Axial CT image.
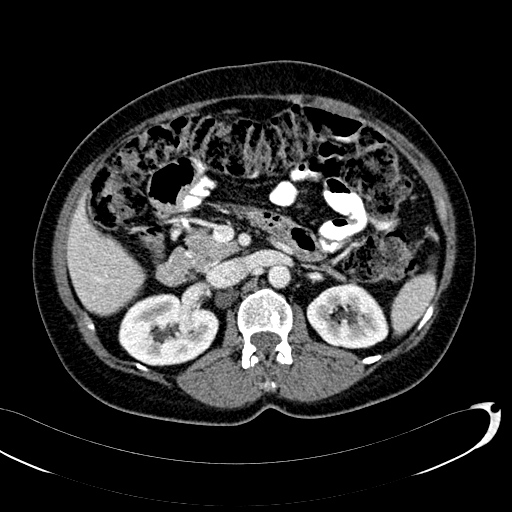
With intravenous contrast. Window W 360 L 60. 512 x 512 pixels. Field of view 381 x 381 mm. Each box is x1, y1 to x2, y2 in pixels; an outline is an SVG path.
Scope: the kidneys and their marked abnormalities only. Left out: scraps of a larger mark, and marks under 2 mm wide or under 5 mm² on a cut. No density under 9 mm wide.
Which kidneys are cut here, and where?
Right kidney tissue: x1=118 y1=292 x2=220 y2=368. Left kidney x1=305 y1=283 x2=390 y2=350.
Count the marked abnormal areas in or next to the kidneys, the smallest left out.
None.
No focal abnormality is marked in either kidney on this image.